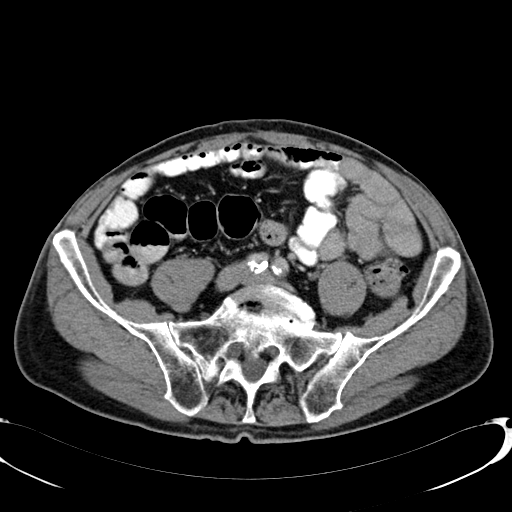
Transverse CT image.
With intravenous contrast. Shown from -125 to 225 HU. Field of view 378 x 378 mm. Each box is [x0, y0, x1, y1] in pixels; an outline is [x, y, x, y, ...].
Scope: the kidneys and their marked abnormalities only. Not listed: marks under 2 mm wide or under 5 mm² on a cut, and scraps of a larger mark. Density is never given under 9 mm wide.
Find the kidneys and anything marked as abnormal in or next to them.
No kidney is on this slice, which lies roughly 3 cm below the level of the kidneys.